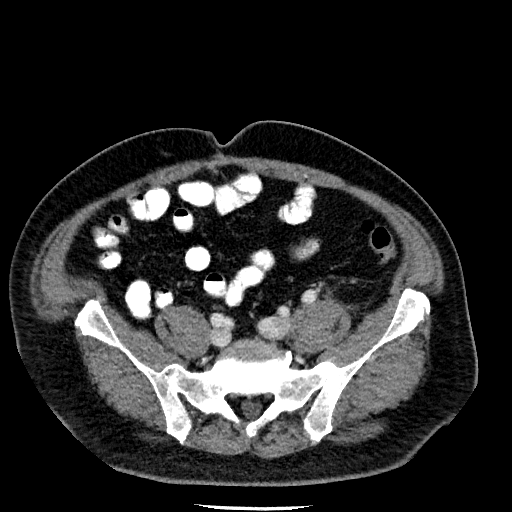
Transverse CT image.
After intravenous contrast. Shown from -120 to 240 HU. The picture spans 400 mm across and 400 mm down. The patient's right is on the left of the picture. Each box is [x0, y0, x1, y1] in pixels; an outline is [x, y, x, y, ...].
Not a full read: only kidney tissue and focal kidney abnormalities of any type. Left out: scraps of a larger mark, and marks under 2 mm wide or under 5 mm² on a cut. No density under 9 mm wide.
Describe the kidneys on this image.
This slice is about 6 cm below the level of the kidney and shows no kidney.